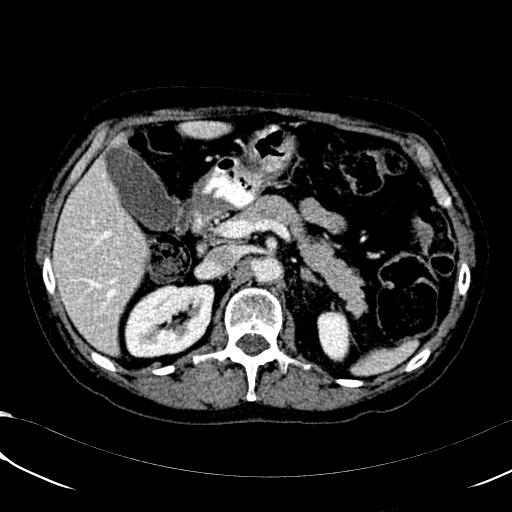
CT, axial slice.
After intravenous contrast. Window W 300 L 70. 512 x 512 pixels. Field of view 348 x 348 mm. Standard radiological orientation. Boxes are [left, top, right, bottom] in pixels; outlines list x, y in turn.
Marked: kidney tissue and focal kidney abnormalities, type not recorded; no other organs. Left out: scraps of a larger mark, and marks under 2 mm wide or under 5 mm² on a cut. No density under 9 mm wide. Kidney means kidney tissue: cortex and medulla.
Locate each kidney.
Right kidney [122, 281, 217, 360]. The left renal parenchyma is at [316, 311, 350, 363]; the slice crosses its upper third.
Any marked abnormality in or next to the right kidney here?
No. The right kidney shows no marked abnormality here.
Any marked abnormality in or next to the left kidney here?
No. No focal abnormality is marked in the left kidney on this image.